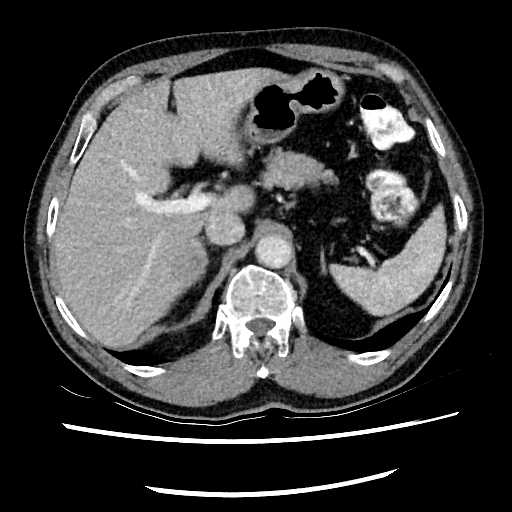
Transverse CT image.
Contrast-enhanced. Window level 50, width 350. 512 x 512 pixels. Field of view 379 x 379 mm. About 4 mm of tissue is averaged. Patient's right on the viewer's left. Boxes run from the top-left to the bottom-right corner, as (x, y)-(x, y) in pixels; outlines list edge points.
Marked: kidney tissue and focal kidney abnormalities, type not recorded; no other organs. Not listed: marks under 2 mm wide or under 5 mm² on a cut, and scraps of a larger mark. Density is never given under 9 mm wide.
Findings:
No right kidney tissue is outlined on this cut, only the mass. The left kidney is not seen on this cut.
Mass next to the right kidney, 1.6 x 1.3 cm, at (188, 249)-(206, 272); probably adrenal.